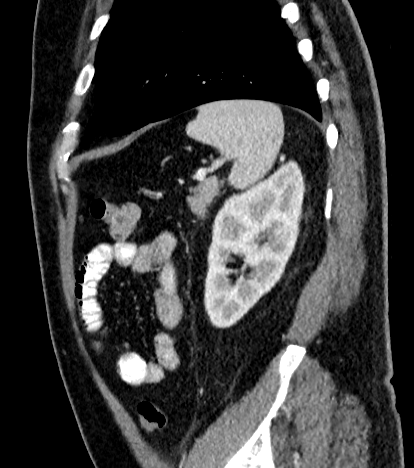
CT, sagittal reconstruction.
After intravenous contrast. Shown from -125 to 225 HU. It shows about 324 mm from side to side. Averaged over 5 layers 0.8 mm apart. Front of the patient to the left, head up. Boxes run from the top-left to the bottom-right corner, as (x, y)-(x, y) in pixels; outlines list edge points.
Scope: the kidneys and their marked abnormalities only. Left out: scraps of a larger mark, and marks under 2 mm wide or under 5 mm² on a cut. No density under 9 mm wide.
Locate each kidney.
The left renal parenchyma is at (203, 161)-(306, 329).
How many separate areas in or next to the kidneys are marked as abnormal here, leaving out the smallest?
None.
No focal lesion is recorded in the left kidney on this cut.